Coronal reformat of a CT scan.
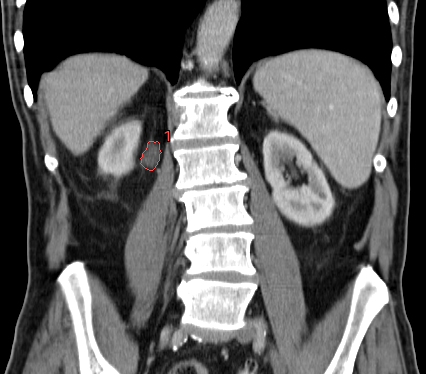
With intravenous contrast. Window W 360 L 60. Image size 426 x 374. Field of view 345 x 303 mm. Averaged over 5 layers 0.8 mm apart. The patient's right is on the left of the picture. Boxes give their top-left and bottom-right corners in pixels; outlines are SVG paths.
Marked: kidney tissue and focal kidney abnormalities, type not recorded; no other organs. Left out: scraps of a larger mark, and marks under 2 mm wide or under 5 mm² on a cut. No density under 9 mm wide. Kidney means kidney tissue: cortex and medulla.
Right kidney x1=97 y1=118 x2=143 y2=180. The left renal parenchyma is at x1=261 y1=128 x2=337 y2=228.
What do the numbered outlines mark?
1. Abnormality of the right kidney, medial part, 22 by 12 mm, separate from the kidney tissue on this cut, joined to it elsewhere; about 20 HU inside.
Marked but not outlined on the picture:
6 by 4 mm abnormality of the left kidney, lateral part, at x1=319 y1=192 x2=327 y2=200.